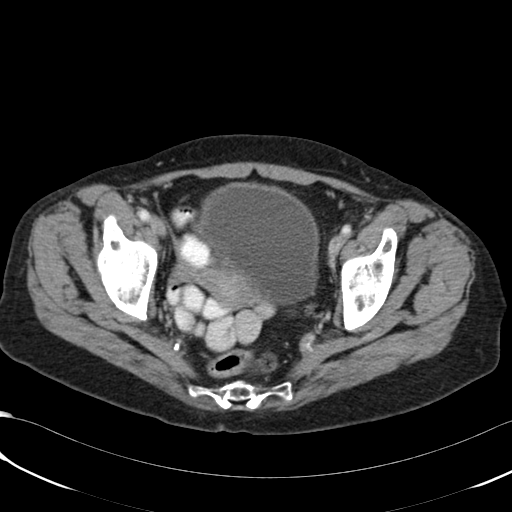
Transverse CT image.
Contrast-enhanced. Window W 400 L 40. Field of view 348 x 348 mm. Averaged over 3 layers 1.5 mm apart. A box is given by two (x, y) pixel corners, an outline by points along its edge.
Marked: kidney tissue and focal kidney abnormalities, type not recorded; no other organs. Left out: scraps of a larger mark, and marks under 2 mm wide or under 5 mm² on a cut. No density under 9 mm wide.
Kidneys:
This slice is roughly 12 cm below the level of the kidneys and shows no kidney.